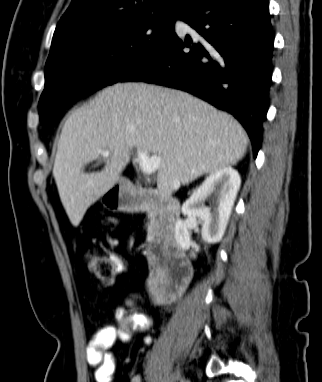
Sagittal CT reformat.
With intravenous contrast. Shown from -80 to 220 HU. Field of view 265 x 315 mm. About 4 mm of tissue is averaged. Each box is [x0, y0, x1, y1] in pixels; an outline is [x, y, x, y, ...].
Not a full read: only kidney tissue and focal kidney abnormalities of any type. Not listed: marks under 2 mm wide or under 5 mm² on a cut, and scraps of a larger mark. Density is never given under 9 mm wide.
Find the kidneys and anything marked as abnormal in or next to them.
Right kidney tissue: in two parts, outline [180, 220, 188, 220, 188, 223, 191, 227, 192, 245, 188, 249, 184, 249, 176, 238, 176, 230, 175, 229, 177, 222] and outline [223, 166, 232, 166, 237, 171, 240, 177, 240, 186, 235, 196, 235, 205, 232, 207, 227, 227, 221, 240, 215, 244, 207, 244, 201, 238, 200, 232, 202, 226, 201, 222, 197, 219, 197, 216, 187, 215, 183, 213, 181, 210, 184, 202, 192, 192, 211, 173].
No lesion is recorded in the right kidney on this cut.